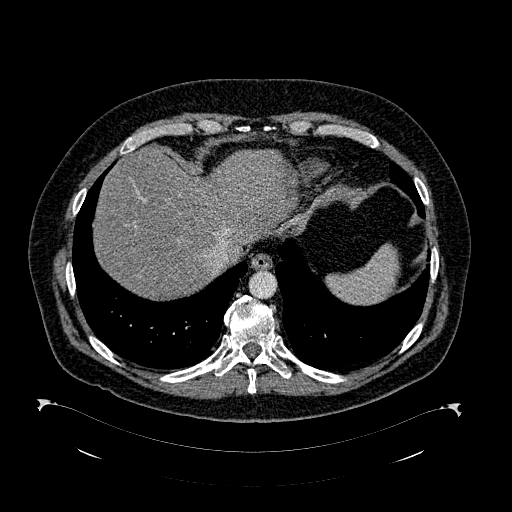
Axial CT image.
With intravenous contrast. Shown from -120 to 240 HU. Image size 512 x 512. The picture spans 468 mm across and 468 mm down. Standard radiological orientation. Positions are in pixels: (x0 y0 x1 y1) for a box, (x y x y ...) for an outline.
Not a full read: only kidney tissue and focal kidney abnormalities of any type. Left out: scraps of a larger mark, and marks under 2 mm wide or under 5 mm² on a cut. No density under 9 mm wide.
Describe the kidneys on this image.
The slice lies above the level of the kidneys, by about 6 cm; no kidney tissue is cut.